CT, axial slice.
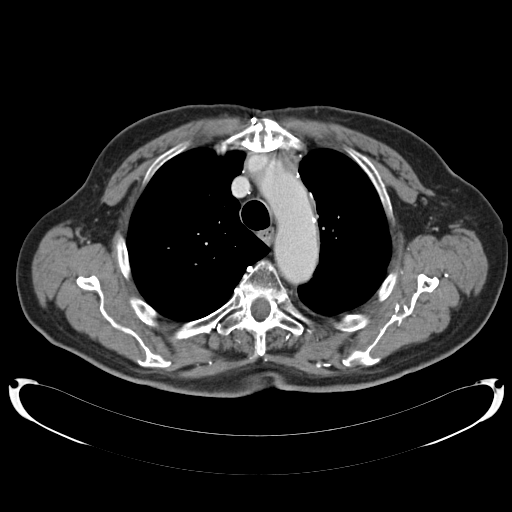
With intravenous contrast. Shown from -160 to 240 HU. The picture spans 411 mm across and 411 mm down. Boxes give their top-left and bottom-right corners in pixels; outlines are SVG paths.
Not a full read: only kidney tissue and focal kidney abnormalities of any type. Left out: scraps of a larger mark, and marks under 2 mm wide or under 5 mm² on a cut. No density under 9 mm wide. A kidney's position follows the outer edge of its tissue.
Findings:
This slice is roughly 21 cm above the level of the kidneys and shows no kidney.